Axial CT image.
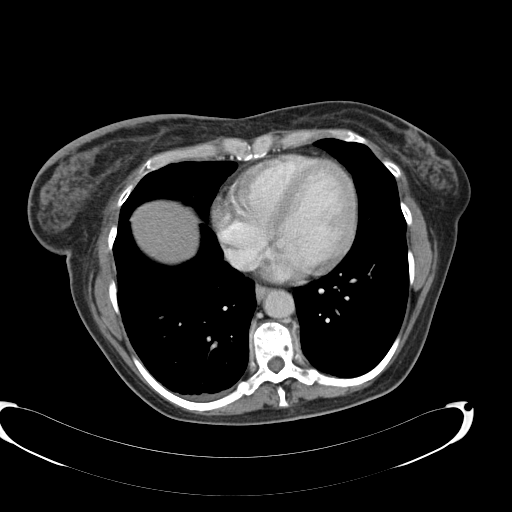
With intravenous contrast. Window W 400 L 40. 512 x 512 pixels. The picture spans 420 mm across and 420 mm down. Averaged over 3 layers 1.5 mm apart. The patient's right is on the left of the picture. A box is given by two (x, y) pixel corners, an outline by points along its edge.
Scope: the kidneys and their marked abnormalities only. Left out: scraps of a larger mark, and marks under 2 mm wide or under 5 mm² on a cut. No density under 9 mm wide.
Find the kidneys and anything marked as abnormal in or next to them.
This slice is about 8 cm above the level of the kidneys and shows no kidney.